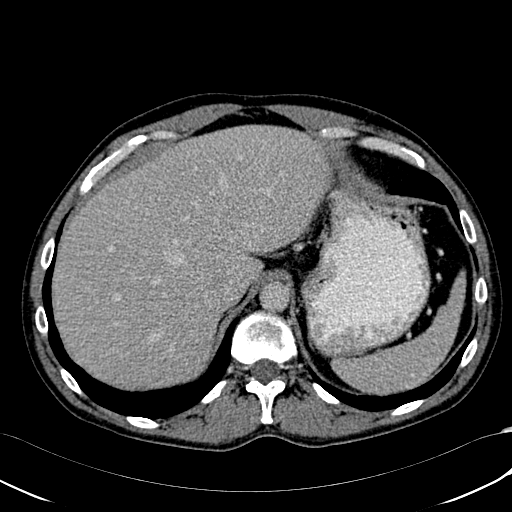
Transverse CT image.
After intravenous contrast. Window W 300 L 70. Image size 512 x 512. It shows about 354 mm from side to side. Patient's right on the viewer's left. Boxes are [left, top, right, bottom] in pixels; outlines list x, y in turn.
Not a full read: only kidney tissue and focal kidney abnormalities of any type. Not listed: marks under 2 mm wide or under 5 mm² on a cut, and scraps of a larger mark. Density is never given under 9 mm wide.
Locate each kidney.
The slice lies above the level of the kidneys, by about 3 cm; no kidney tissue is cut.
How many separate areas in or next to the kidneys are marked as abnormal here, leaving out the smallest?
None.